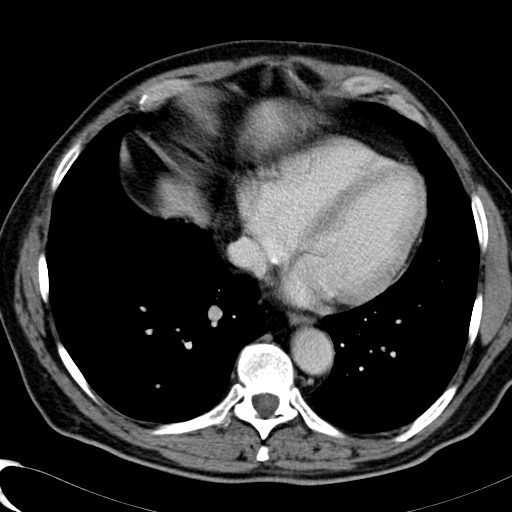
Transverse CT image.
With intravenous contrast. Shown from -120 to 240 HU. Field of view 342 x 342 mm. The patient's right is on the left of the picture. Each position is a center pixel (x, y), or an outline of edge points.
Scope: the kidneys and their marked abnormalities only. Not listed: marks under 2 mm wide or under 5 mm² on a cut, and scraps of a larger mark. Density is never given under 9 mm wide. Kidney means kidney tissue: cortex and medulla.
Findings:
No kidney is on this slice, which lies about 8 cm above the level of the kidneys.